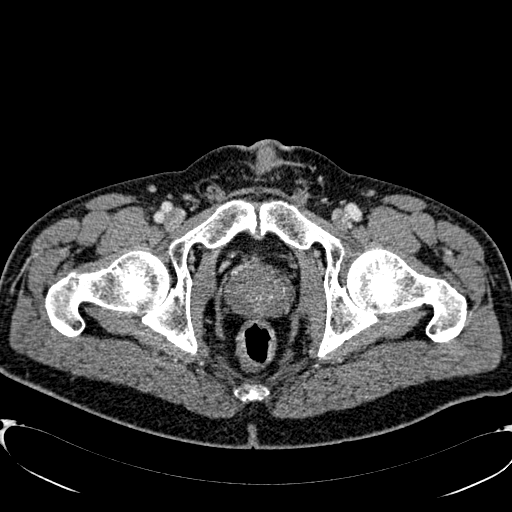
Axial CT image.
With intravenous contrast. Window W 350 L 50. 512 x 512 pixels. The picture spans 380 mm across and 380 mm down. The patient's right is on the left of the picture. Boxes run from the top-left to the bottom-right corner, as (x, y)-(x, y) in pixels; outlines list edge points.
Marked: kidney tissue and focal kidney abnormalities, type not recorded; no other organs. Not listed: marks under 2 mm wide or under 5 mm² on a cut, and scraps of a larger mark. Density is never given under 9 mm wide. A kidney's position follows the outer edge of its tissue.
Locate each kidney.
No kidney is on this slice, which lies roughly 19 cm below the level of the kidney.
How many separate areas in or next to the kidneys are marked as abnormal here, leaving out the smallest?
None.